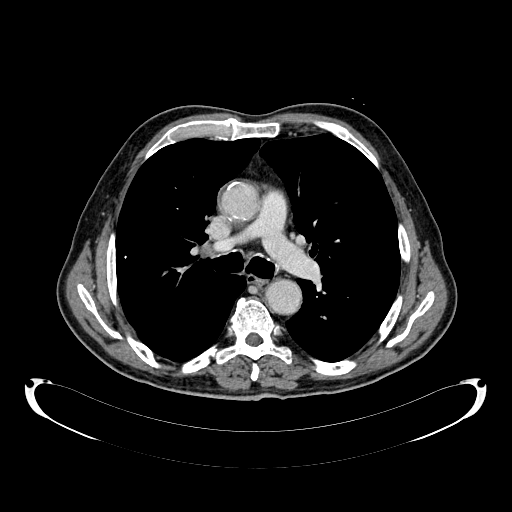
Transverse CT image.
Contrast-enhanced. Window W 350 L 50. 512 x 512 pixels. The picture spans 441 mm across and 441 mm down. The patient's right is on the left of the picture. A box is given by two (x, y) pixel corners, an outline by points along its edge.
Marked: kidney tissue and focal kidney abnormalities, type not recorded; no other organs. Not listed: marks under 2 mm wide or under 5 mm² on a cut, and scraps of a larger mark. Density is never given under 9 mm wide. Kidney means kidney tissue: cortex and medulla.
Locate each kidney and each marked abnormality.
No kidney is on this slice, which lies about 15 cm above the level of the kidneys.